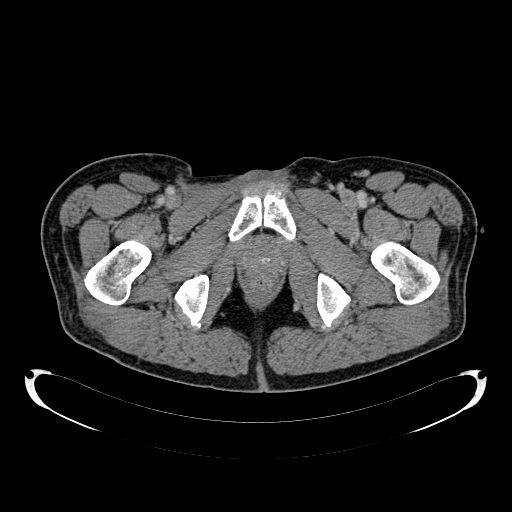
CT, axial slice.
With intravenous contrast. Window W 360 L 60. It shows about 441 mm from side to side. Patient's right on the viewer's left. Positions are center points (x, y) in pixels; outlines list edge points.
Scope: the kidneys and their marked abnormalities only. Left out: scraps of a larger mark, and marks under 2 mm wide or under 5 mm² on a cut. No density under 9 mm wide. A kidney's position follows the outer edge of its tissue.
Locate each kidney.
No kidney is on this slice, which lies roughly 18 cm below the level of the kidneys.
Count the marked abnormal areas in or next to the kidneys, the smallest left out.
None.